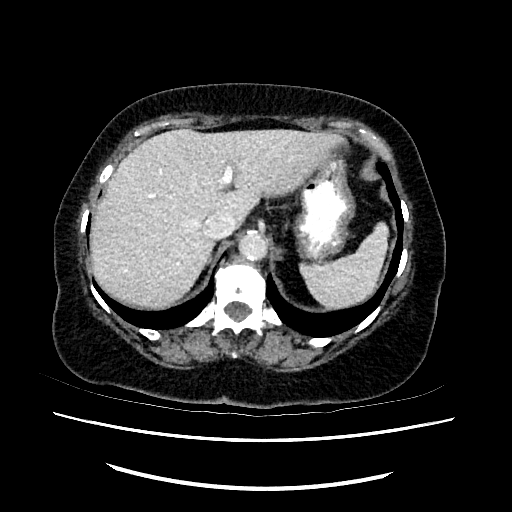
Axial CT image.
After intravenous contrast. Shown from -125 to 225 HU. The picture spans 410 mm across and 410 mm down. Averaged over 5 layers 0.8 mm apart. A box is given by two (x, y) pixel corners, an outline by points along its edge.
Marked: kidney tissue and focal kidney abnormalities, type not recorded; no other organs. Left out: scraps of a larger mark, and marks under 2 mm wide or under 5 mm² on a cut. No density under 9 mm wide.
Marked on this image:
No kidney is on this slice, which lies less than 3 cm above the level of the kidneys.